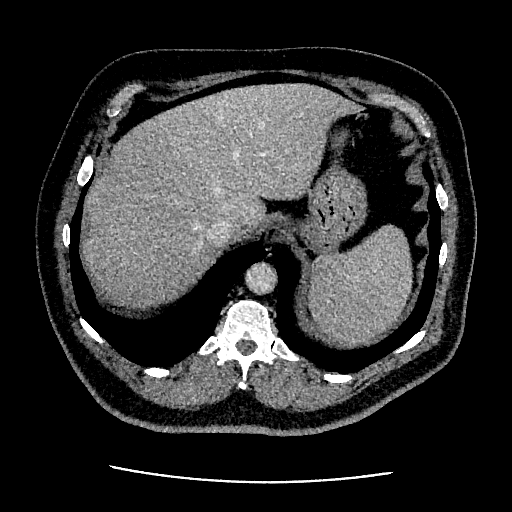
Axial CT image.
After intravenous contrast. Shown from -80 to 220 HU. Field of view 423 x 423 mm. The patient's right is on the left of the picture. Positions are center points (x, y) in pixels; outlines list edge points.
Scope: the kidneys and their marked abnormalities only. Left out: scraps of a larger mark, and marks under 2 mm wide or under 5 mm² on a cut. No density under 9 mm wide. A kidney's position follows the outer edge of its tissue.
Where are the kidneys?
No kidney is on this slice, which lies roughly 3 cm above the level of the kidneys.
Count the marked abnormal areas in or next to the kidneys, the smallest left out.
None.